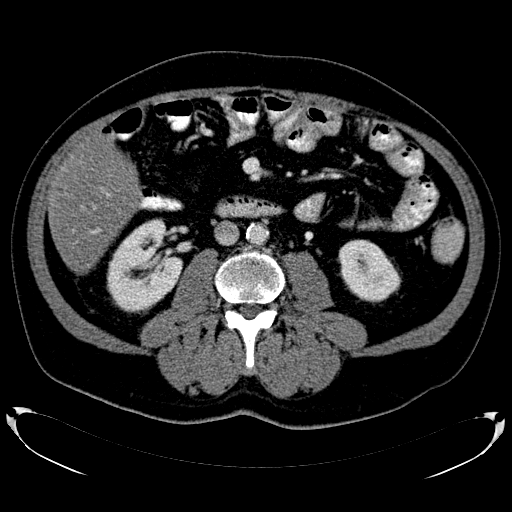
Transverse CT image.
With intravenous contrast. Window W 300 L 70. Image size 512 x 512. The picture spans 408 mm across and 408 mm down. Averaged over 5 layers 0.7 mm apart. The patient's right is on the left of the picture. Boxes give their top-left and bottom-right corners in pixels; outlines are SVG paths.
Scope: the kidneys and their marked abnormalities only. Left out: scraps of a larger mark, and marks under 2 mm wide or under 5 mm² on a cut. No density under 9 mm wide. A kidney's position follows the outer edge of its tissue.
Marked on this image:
Right kidney tissue: x1=106 y1=218 x2=184 y2=313; the slice crosses its middle third. Left kidney x1=337 y1=238 x2=402 y2=303, cut through its lower third.
No focal abnormality is marked in either kidney on this image.